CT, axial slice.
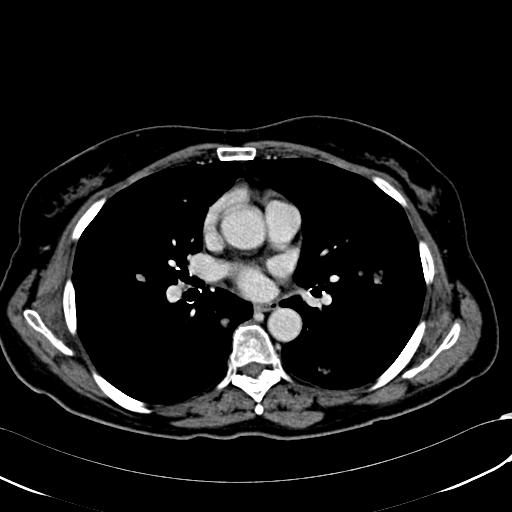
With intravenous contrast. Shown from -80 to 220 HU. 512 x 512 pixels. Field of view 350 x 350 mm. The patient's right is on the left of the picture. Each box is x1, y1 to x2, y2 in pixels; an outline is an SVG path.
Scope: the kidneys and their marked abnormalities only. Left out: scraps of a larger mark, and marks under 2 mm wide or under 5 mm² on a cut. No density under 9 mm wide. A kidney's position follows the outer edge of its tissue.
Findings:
This slice is roughly 14 cm above the level of the kidneys and shows no kidney.